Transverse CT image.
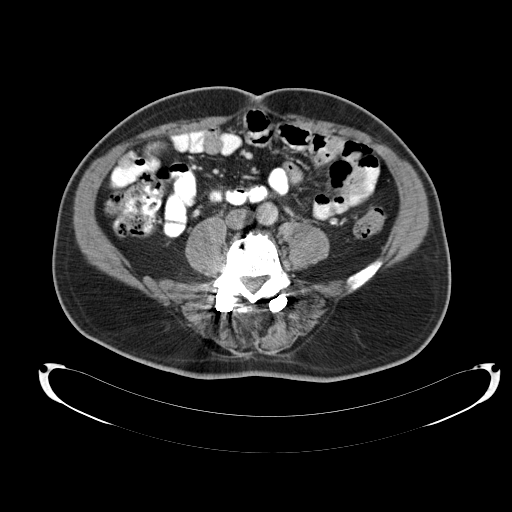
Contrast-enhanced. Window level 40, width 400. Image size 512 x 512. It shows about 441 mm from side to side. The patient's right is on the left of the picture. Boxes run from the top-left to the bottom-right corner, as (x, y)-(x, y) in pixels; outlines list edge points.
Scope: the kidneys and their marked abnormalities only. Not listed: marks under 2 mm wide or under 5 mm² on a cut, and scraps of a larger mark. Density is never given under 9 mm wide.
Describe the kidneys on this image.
This slice is less than 3 cm below the level of the kidneys and shows no kidney.